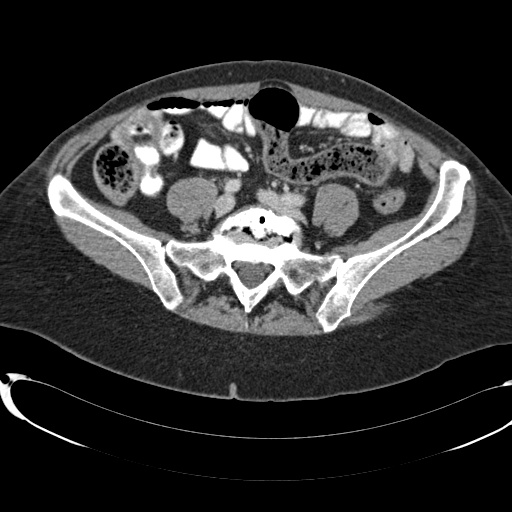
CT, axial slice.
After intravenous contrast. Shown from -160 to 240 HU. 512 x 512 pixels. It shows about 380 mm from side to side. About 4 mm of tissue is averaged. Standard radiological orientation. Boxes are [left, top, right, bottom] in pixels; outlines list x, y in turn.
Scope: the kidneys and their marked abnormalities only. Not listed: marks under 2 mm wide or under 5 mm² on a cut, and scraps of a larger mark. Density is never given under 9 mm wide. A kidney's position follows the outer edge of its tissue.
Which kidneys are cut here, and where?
The slice lies below the level of the kidneys, by less than 3 cm; no kidney tissue is cut.
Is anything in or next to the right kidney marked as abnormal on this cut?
No.
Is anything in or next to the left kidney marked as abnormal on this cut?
No.